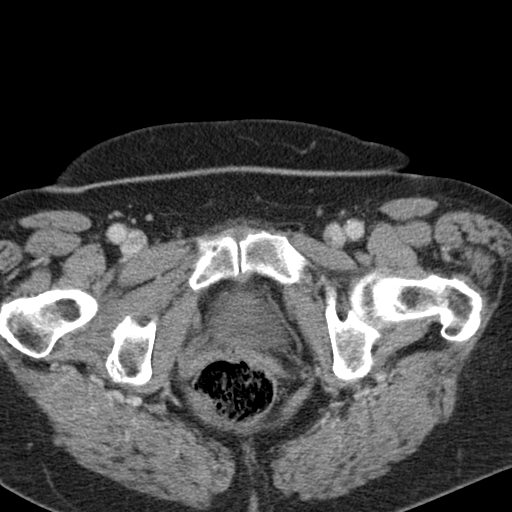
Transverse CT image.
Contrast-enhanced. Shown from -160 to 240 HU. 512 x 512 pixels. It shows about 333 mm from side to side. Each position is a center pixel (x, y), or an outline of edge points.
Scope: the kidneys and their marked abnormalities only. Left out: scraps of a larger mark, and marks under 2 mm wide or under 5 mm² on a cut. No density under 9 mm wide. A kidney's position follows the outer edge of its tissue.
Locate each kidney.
The slice lies below the level of the kidneys, by about 18 cm; no kidney tissue is cut.
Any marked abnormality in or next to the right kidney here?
No.
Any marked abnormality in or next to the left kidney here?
No.